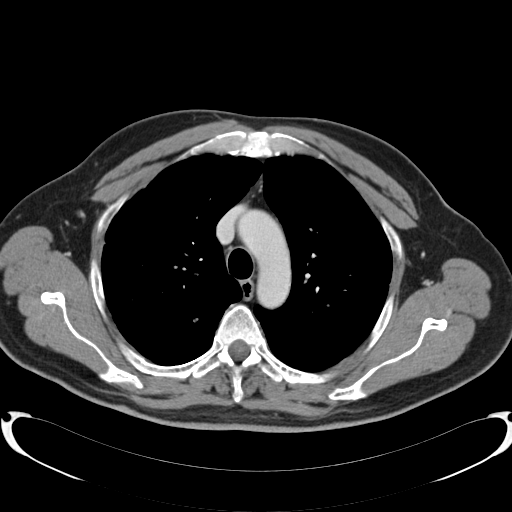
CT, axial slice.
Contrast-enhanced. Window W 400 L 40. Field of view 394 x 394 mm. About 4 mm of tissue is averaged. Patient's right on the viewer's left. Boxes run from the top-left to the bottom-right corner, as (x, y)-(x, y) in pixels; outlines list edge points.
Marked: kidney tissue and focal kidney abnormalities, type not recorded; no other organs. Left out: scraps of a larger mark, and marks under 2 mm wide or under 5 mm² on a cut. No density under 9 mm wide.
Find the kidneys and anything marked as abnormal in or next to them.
No kidney is on this slice, which lies about 19 cm above the level of the kidneys.